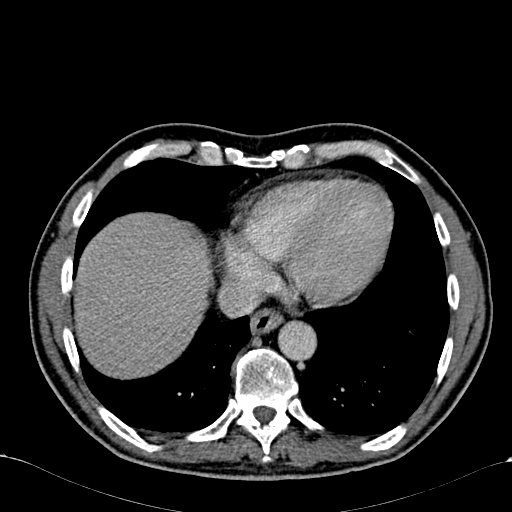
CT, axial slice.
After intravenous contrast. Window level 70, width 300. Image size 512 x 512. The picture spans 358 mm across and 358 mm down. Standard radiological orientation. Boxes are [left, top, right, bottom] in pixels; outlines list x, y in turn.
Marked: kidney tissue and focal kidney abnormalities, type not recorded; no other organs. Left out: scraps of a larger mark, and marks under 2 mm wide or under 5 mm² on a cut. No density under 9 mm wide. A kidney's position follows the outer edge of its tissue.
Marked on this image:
The slice lies above the level of the kidney, by roughly 7 cm; no kidney tissue is cut.